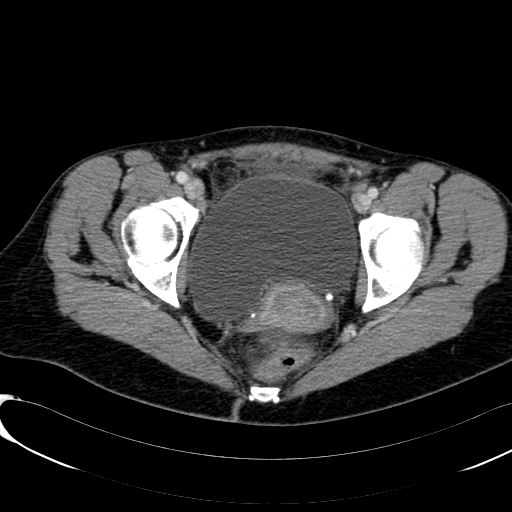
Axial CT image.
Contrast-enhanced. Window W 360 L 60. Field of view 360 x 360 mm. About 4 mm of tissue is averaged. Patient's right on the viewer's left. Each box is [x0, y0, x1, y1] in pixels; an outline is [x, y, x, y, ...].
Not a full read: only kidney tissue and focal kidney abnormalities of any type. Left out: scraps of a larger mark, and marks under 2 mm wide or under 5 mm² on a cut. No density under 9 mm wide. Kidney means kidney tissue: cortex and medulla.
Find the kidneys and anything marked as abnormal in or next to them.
The slice lies below the level of the kidneys, by roughly 15 cm; no kidney tissue is cut.